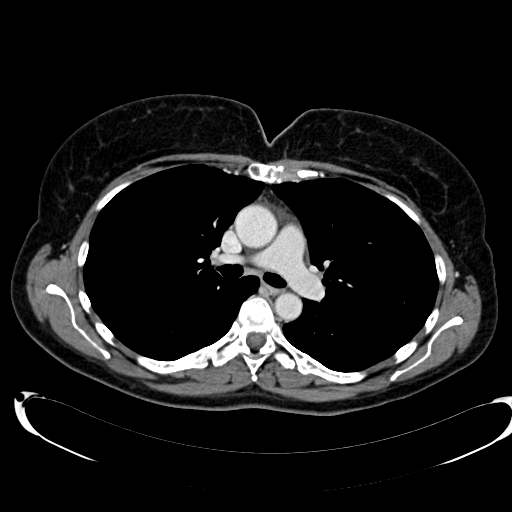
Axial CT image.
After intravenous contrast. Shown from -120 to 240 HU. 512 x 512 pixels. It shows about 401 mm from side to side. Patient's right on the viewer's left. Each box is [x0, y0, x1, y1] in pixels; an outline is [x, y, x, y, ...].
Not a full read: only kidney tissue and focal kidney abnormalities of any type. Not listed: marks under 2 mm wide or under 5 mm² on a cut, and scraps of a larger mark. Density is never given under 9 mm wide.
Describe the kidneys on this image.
The slice lies above the level of the kidneys, by roughly 17 cm; no kidney tissue is cut.